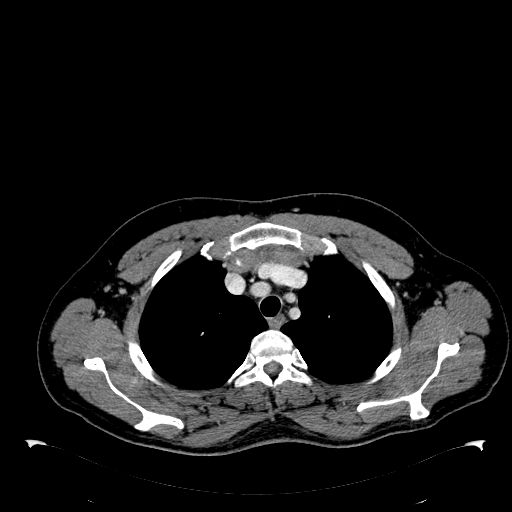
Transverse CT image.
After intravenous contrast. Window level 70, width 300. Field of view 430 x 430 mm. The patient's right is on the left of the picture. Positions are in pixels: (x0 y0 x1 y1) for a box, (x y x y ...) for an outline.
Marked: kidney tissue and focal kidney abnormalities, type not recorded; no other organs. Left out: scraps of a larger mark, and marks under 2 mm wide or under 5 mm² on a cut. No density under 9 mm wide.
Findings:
The slice lies above the level of the kidneys, by roughly 23 cm; no kidney tissue is cut.